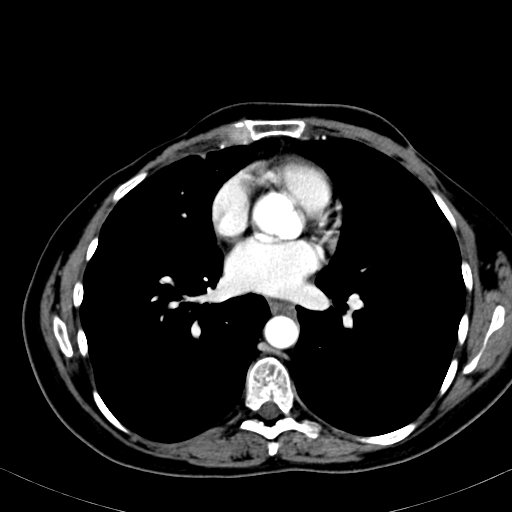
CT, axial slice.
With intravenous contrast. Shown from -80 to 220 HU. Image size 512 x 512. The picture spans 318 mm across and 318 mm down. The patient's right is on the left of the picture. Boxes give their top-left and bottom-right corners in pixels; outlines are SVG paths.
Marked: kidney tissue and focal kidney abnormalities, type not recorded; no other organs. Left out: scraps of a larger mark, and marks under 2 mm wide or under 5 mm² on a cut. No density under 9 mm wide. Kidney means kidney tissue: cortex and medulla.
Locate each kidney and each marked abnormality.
The slice lies above the level of the kidneys, by roughly 11 cm; no kidney tissue is cut.